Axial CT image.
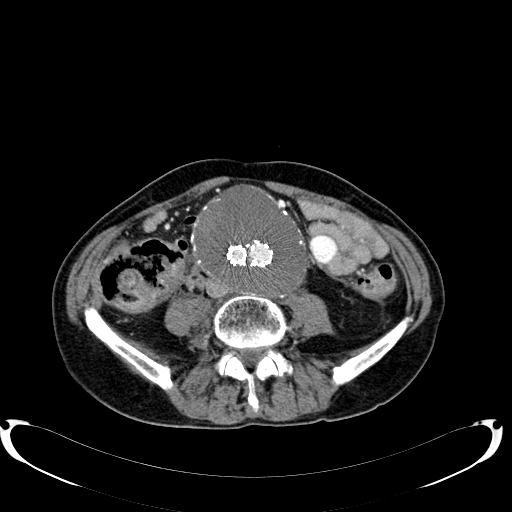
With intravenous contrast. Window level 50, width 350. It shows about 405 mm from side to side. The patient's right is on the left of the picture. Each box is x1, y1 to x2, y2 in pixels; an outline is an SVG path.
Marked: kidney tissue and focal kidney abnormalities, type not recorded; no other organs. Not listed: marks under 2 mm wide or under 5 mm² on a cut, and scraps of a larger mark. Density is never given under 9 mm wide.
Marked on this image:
This slice is less than 3 cm below the level of the kidney and shows no kidney.